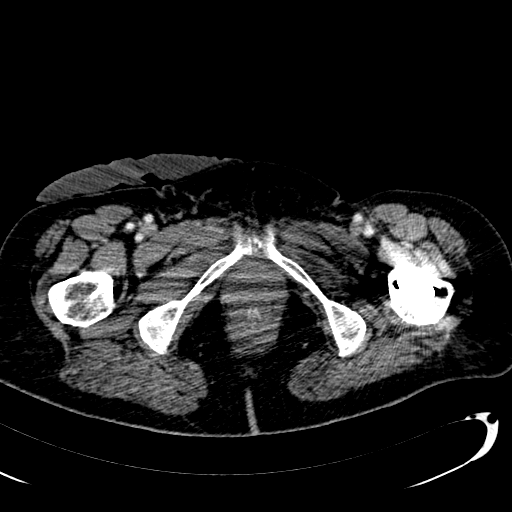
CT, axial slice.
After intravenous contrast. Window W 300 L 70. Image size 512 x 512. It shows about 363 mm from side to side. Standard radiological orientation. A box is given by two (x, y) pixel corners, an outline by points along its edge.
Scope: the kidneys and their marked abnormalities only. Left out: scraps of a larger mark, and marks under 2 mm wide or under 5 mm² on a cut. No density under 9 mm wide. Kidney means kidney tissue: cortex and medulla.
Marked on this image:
This slice is roughly 17 cm below the level of the kidneys and shows no kidney.